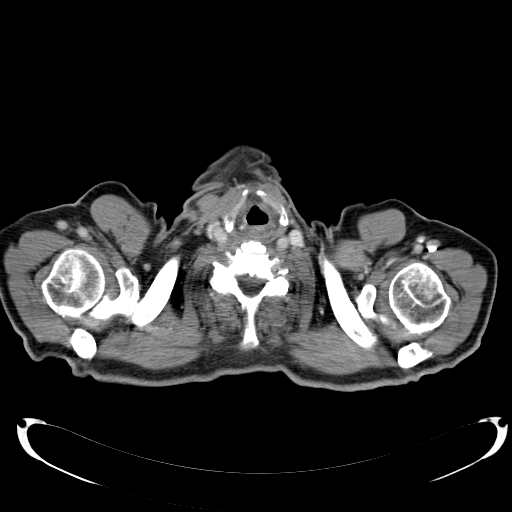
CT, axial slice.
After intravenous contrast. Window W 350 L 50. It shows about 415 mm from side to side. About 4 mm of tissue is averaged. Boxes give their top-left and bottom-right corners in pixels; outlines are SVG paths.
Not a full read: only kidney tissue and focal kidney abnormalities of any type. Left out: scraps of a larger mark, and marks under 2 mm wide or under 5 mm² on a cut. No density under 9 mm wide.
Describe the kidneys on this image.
The slice lies above the level of the kidneys, by about 33 cm; no kidney tissue is cut.